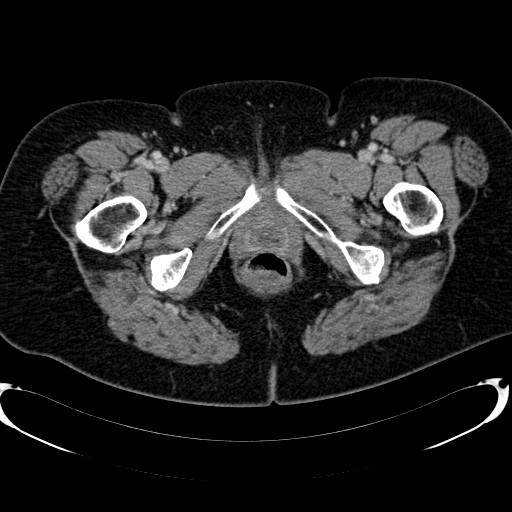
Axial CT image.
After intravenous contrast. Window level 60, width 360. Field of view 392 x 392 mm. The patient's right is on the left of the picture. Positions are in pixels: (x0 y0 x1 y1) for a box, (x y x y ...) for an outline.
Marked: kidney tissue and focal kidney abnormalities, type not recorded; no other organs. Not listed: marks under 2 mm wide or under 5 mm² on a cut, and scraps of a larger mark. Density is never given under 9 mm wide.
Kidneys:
The slice lies below the level of the kidneys, by roughly 20 cm; no kidney tissue is cut.